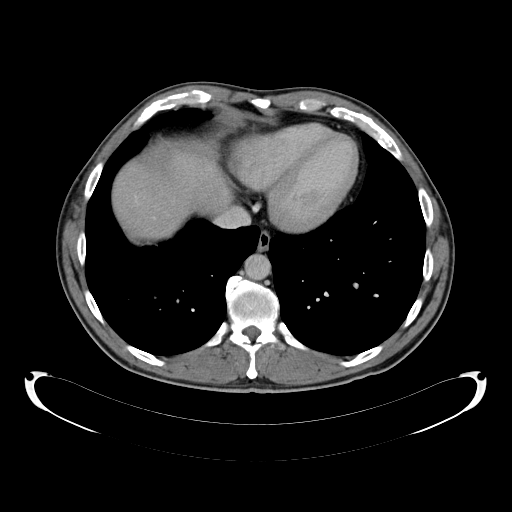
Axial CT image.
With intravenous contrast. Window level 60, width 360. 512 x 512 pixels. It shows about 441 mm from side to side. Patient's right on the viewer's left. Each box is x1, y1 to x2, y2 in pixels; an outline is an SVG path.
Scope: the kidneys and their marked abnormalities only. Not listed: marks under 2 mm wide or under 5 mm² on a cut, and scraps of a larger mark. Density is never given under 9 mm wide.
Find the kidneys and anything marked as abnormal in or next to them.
This slice is roughly 6 cm above the level of the kidneys and shows no kidney.